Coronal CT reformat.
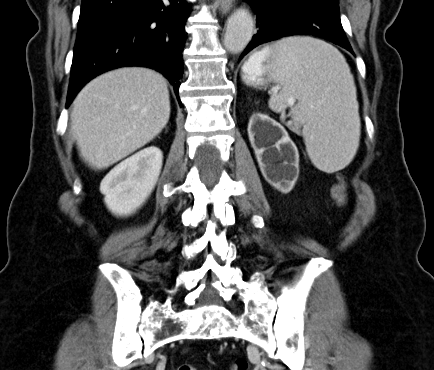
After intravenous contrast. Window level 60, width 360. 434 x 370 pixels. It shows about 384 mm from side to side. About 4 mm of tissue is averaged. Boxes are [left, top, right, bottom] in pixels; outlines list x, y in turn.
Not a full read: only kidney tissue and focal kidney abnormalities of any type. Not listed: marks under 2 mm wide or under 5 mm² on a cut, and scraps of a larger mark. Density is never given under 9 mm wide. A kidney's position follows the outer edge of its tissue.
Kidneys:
Right kidney tissue: [99, 144, 165, 218]. The left renal parenchyma is at [245, 111, 302, 195].
No focal abnormality is marked in either kidney on this image.